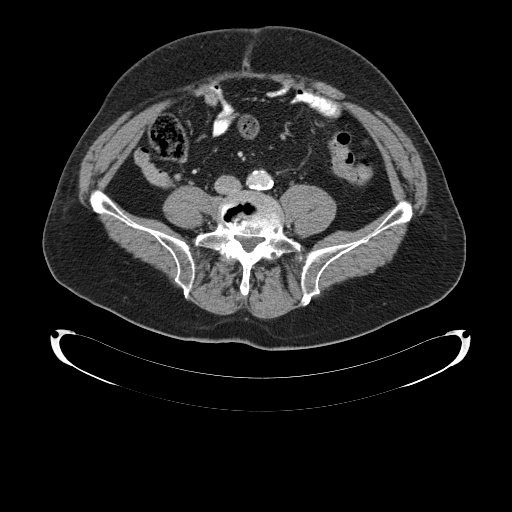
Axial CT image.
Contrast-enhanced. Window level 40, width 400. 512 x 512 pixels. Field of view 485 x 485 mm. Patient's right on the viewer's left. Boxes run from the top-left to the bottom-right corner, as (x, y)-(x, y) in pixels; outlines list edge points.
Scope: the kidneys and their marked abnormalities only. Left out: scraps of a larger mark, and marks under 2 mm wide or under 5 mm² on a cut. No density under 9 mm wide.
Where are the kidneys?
This slice is about 3 cm below the level of the kidneys and shows no kidney.
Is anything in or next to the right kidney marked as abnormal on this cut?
No.
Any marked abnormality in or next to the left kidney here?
No.